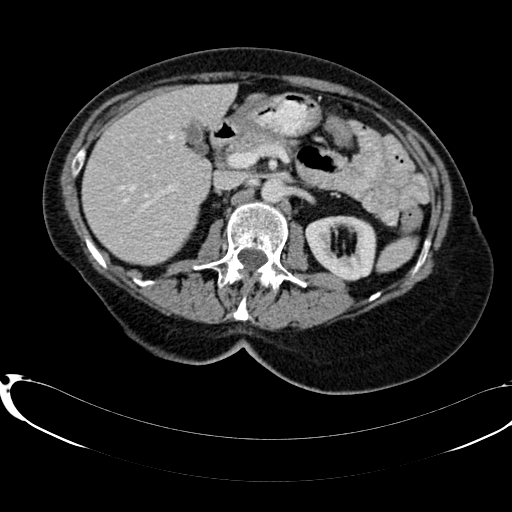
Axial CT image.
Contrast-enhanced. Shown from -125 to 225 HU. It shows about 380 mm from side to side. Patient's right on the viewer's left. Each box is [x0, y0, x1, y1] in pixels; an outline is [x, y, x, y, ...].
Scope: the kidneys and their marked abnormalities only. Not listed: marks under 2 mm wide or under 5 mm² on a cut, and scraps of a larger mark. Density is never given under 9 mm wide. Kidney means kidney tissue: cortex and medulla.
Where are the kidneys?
No right kidney on this image. The left renal parenchyma is at [304, 215, 377, 282]; the slice crosses its upper pole.
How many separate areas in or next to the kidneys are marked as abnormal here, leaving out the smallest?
None.
No focal lesion is recorded in the left kidney on this cut.